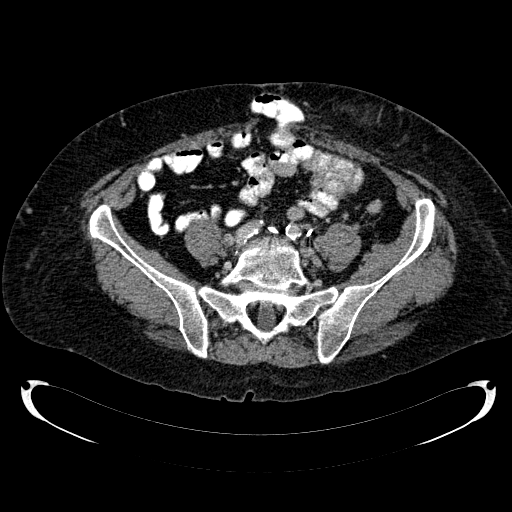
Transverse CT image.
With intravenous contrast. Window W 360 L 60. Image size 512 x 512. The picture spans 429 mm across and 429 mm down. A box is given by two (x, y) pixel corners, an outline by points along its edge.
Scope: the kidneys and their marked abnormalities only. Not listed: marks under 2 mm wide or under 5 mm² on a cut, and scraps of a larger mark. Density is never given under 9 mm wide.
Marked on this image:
The slice lies below the level of the kidney, by roughly 7 cm; no kidney tissue is cut.